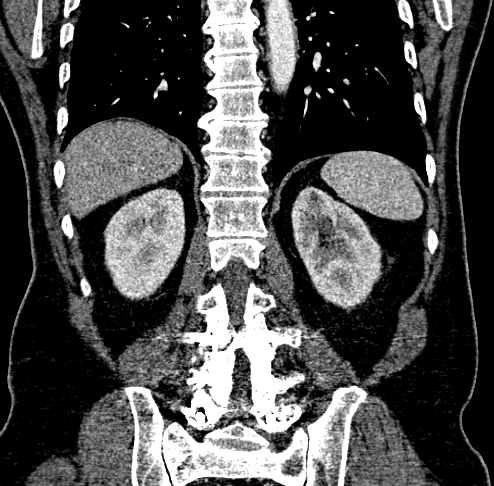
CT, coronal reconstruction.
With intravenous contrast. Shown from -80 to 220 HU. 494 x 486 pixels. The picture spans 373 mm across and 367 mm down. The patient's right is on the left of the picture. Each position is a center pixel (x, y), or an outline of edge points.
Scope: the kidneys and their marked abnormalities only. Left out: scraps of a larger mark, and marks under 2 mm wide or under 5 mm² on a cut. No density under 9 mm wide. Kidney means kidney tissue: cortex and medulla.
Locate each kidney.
Right kidney tissue: outline (158, 188) (177, 190) (182, 198) (185, 214) (183, 248) (175, 265) (169, 271) (163, 283) (155, 292) (151, 295) (139, 299) (128, 299) (121, 292) (118, 291) (117, 286) (114, 283) (112, 276) (108, 273) (108, 269) (105, 265) (104, 232) (111, 218) (121, 207) (147, 192). Left kidney tissue: outline (306, 187) (321, 189) (335, 200) (346, 204) (350, 207) (364, 221) (378, 244) (379, 252) (382, 257) (382, 270) (380, 276) (374, 289) (371, 292) (370, 297) (364, 303) (353, 309) (347, 309) (339, 305) (333, 304) (329, 300) (325, 299) (316, 290) (299, 254) (298, 248) (294, 240) (292, 212) (294, 203) (298, 195) (302, 189).
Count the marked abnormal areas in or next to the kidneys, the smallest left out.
One.
- Lesion of the left kidney, upper pole, 10 by 9 mm, at center (314, 197).
No lesion is recorded in the right kidney on this cut.